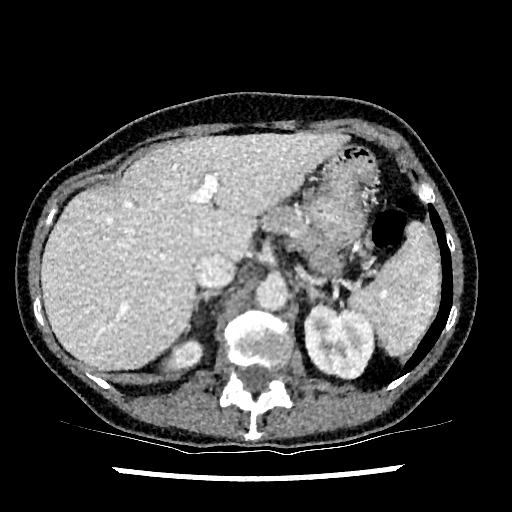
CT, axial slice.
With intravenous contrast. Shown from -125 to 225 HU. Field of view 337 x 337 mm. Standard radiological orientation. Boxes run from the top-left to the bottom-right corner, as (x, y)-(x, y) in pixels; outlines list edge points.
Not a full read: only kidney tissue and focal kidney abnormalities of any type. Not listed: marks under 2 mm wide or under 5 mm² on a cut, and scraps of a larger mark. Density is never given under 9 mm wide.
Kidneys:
Right kidney tissue: outline (187, 340) (196, 340) (202, 346) (201, 362) (194, 368) (191, 369) (180, 370) (177, 372) (161, 371) (161, 368) (163, 367) (163, 363) (172, 355) (173, 349) (176, 346) (180, 345) (181, 343) (186, 342); the slice crosses its upper pole. Left kidney tissue: outline (318, 305) (331, 308) (338, 314) (341, 314) (343, 311) (351, 311) (352, 313) (357, 314) (361, 318) (365, 319) (371, 325) (372, 330) (374, 331) (375, 339) (374, 352) (372, 353) (371, 359) (369, 360) (365, 372) (360, 377) (353, 378) (352, 380) (345, 380) (344, 378) (337, 377) (336, 375) (325, 374) (317, 366) (314, 365) (313, 361) (308, 356) (307, 344) (305, 343) (305, 321) (307, 320) (308, 314) (311, 312) (311, 310) (314, 307) (317, 307), at the level of its upper pole.
No focal abnormality is marked in either kidney on this image.